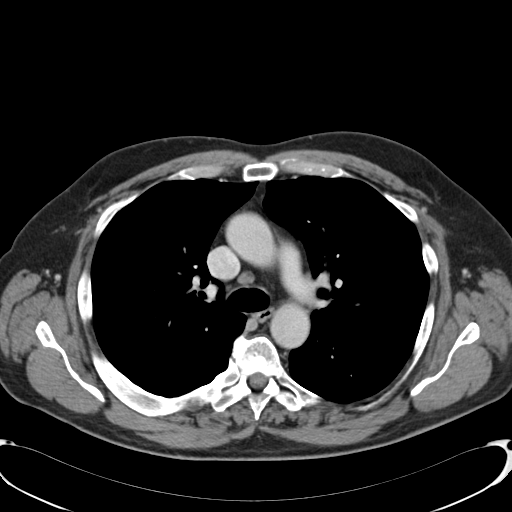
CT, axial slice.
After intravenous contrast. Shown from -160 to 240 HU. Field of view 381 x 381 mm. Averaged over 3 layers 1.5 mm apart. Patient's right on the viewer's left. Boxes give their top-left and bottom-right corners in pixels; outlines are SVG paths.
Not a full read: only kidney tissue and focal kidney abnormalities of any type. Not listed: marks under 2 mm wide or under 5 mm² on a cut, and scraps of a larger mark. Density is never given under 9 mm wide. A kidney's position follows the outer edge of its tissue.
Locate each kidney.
The slice lies above the level of the kidneys, by about 20 cm; no kidney tissue is cut.
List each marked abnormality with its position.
None.